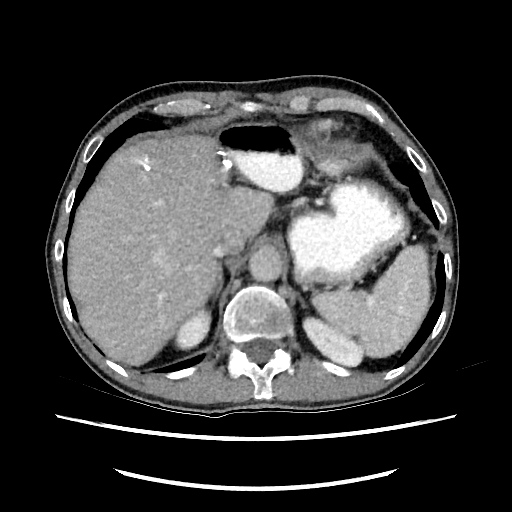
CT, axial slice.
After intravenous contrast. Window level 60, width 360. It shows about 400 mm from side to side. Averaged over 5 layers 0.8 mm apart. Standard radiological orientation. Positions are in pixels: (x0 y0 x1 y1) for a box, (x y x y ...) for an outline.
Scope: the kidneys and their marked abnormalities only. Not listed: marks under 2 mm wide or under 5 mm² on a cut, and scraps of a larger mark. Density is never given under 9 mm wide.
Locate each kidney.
Right kidney tissue: (176 310 212 349), at the level of its upper pole. Left kidney tissue: (302 317 363 369), at the level of its upper pole.
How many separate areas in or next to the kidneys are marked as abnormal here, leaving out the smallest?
None.
No focal abnormality is marked in either kidney on this image.